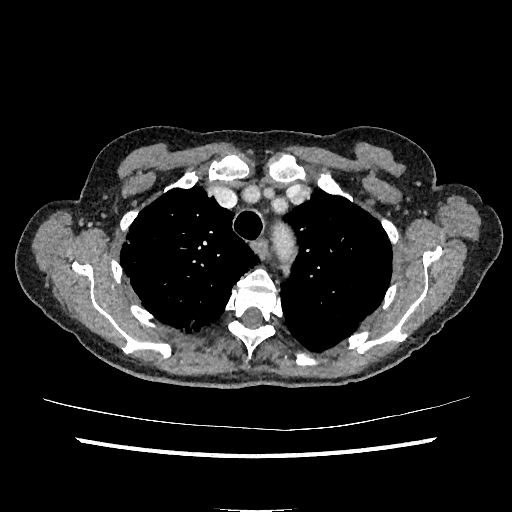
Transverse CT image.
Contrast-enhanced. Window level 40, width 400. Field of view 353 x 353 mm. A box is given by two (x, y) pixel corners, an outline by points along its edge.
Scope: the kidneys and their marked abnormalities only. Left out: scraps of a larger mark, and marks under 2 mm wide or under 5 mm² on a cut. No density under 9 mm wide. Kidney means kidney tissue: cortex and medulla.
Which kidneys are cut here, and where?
No kidney is on this slice, which lies about 21 cm above the level of the kidneys.
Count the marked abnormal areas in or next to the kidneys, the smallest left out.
None.